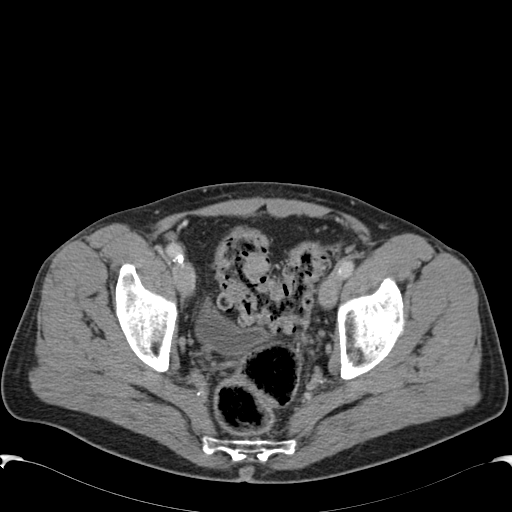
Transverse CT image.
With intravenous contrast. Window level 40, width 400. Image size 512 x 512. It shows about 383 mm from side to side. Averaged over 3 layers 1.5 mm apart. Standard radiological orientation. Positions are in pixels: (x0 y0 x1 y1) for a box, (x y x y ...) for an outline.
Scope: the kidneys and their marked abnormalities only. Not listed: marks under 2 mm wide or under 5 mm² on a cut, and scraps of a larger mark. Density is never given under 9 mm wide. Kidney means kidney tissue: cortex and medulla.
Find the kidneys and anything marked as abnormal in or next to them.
The slice lies below the level of the kidneys, by about 14 cm; no kidney tissue is cut.